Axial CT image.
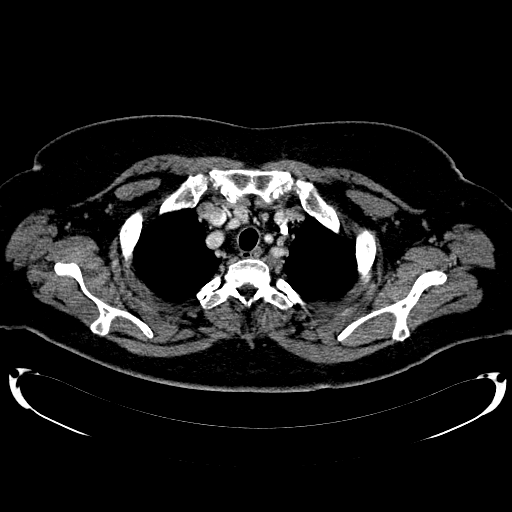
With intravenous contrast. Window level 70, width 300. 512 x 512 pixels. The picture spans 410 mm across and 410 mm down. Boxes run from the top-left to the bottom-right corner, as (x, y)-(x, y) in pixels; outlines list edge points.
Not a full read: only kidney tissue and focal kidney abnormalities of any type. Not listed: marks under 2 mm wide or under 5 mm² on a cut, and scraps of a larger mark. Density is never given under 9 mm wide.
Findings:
This slice is about 30 cm above the level of the kidney and shows no kidney.